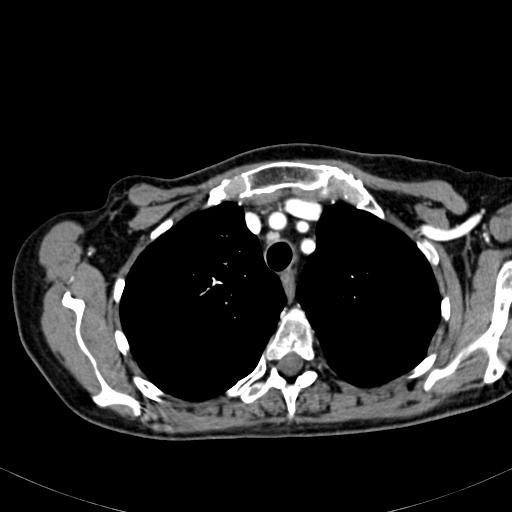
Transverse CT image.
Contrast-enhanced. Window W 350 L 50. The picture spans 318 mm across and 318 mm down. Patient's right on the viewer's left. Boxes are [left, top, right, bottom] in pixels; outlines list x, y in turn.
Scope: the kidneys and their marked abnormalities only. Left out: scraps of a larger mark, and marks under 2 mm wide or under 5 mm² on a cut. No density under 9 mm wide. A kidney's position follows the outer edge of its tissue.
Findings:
No kidney is on this slice, which lies roughly 20 cm above the level of the kidneys.